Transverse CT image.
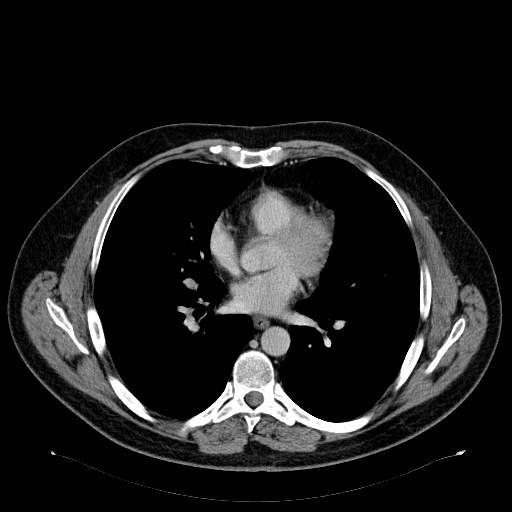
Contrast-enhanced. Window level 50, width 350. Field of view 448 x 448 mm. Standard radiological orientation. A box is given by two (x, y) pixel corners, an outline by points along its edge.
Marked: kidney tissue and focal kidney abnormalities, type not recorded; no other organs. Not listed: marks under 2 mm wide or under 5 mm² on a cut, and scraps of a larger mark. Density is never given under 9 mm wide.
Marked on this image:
The slice lies above the level of the kidneys, by about 12 cm; no kidney tissue is cut.